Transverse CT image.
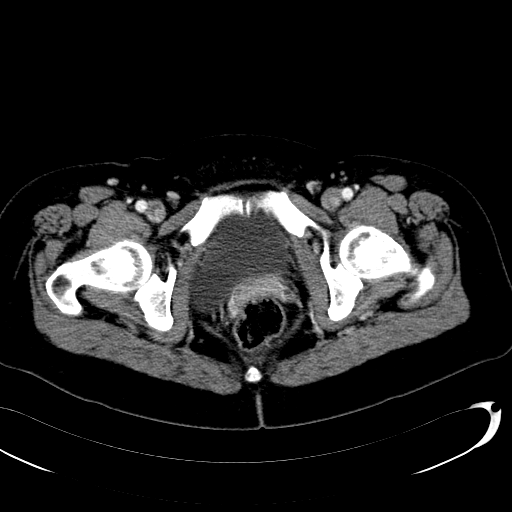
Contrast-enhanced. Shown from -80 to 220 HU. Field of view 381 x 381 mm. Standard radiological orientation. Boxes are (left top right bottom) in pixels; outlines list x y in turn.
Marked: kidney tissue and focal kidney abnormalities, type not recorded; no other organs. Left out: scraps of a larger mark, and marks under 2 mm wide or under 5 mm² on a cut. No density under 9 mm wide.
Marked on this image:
This slice is roughly 16 cm below the level of the kidneys and shows no kidney.